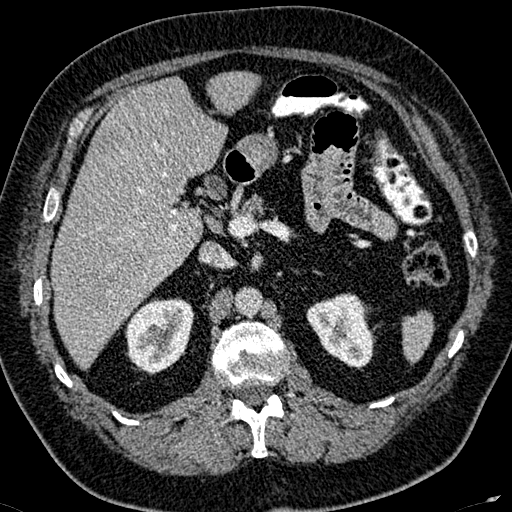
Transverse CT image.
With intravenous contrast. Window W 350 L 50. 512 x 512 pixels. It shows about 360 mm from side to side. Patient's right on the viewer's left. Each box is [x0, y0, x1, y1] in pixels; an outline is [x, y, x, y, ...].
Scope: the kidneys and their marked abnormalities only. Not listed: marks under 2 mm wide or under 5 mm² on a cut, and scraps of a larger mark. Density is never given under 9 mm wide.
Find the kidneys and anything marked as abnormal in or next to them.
Right kidney tissue: outline [154, 300, 182, 300, 183, 302, 188, 303, 193, 311, 193, 323, 191, 336, 189, 337, 188, 344, 186, 345, 185, 351, 183, 352, 182, 356, 171, 366, 162, 368, 160, 372, 149, 373, 148, 371, 142, 370, 141, 368, 135, 366, 132, 363, 131, 359, 129, 358, 127, 329, 128, 323, 134, 316, 134, 314, 142, 306, 153, 302]; the slice crosses its upper pole. Left kidney tissue: outline [338, 294, 354, 294, 366, 306, 367, 325, 371, 333, 373, 334, 374, 338, 373, 356, 371, 357, 371, 360, 368, 362, 366, 366, 350, 366, 349, 364, 344, 363, 339, 358, 330, 354, 321, 344, 319, 335, 313, 329, 313, 327, 310, 324, 309, 318, 307, 317, 307, 311, 313, 304, 323, 302, 324, 300, 332, 299], at the level of its upper pole.
No abnormality is recorded in either kidney on this cut.